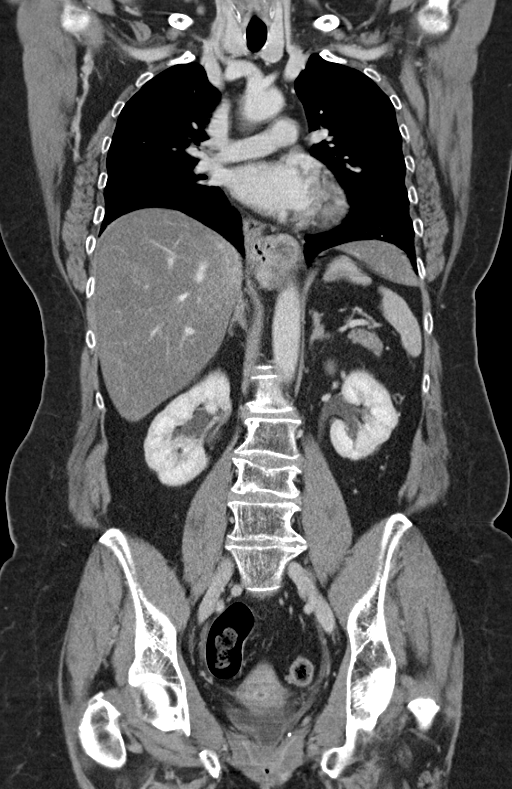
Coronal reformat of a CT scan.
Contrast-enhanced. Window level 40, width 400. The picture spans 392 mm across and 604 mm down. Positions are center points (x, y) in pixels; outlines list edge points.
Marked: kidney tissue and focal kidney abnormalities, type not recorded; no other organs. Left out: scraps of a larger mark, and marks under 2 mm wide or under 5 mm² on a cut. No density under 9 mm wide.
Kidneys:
Right kidney tissue: outline (215, 372) (222, 373) (228, 381) (229, 397) (231, 403) (230, 415) (227, 419) (224, 419) (223, 409) (219, 409) (217, 412) (211, 412) (204, 404) (200, 403) (190, 417) (174, 431) (171, 439) (173, 444) (176, 446) (185, 441) (194, 441) (199, 443) (206, 456) (206, 465) (202, 471) (190, 481) (179, 486) (172, 486) (167, 484) (162, 481) (158, 474) (151, 467) (148, 466) (146, 460) (145, 443) (150, 425) (155, 418) (171, 402). Left kidney tissue: outline (357, 371) (364, 371) (369, 373) (381, 384) (387, 392) (391, 400) (391, 404) (395, 408) (398, 422) (391, 431) (388, 440) (374, 453) (360, 460) (351, 460) (343, 457) (334, 447) (330, 436) (330, 425) (333, 420) (343, 420) (344, 429) (348, 437) (354, 439) (359, 436) (359, 433) (366, 420) (366, 407) (362, 404) (354, 403) (348, 400) (344, 396) (342, 389) (351, 375).
No abnormality is recorded in either kidney on this cut.